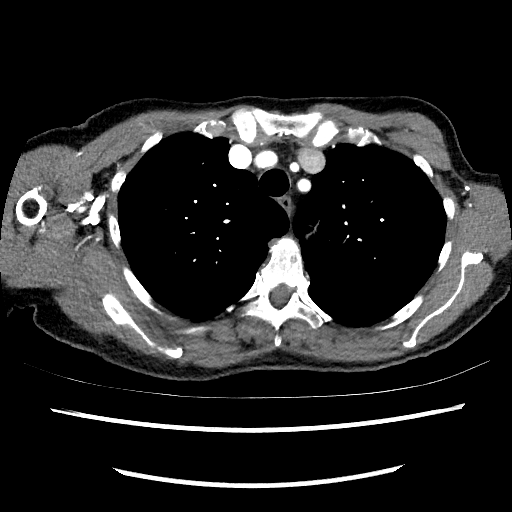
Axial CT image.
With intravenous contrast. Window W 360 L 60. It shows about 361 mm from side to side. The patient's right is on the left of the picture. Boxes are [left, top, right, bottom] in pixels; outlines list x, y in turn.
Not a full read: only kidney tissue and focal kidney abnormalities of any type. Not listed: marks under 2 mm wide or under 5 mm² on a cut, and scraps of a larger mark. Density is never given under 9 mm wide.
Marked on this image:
The slice lies above the level of the kidneys, by about 17 cm; no kidney tissue is cut.